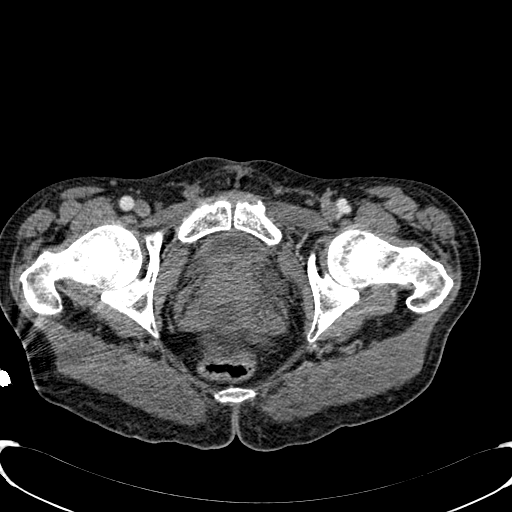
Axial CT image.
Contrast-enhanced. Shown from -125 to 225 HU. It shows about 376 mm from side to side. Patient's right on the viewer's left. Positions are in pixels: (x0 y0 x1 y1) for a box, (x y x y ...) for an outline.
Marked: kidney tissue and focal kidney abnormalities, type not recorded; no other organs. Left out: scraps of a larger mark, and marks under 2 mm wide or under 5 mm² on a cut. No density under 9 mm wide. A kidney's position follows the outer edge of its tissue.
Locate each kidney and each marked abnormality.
This slice is about 17 cm below the level of the kidneys and shows no kidney.